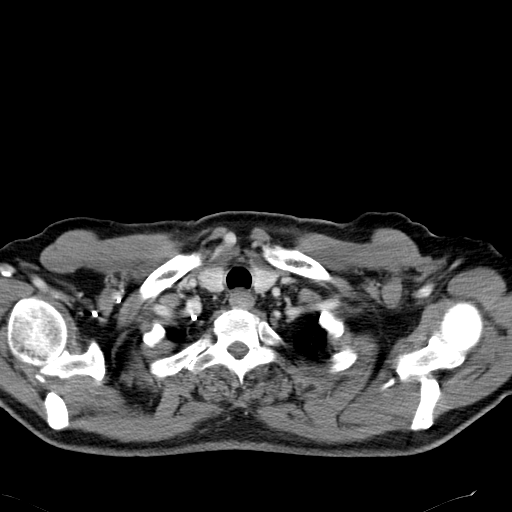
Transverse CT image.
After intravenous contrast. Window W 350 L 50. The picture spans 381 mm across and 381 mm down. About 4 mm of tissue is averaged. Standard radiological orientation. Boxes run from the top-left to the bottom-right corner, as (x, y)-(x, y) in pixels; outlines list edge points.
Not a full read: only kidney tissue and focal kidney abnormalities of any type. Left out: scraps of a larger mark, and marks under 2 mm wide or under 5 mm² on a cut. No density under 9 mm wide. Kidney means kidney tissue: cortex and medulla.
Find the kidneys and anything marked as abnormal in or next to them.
No kidney is on this slice, which lies roughly 25 cm above the level of the kidneys.